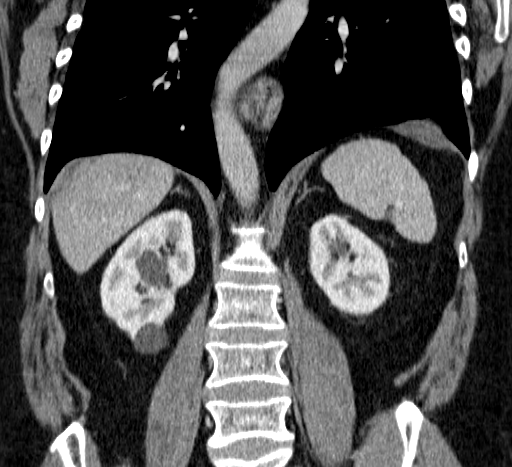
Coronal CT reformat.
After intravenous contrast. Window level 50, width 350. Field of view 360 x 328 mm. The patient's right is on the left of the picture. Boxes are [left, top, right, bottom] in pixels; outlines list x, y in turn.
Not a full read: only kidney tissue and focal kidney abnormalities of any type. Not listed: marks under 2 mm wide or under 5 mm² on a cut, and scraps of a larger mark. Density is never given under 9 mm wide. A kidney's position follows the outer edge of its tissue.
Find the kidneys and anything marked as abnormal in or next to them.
Right kidney tissue: outline [176, 209, 187, 213, 191, 220, 193, 245, 195, 249, 195, 271, 189, 282, 177, 288, 174, 291, 174, 305, 170, 314, 165, 319, 163, 324, 146, 324, 138, 331, 134, 338, 105, 312, 101, 299, 102, 278, 104, 276, 105, 269, 115, 253, 134, 230, 150, 218]. Left kidney tissue: outline [331, 213, 335, 213, 346, 218, 353, 226, 356, 226, 370, 239, 372, 239, 383, 250, 387, 258, 388, 270, 390, 273, 390, 284, 387, 298, 375, 311, 366, 315, 350, 314, 338, 309, 331, 303, 311, 272, 311, 228, 315, 222].
Focal abnormality of the right kidney, medial lower pole, 24 by 21 mm, at [132, 322, 167, 354]; about 10 HU inside, close to water in density.
No focal abnormality is marked in the left kidney on this image.